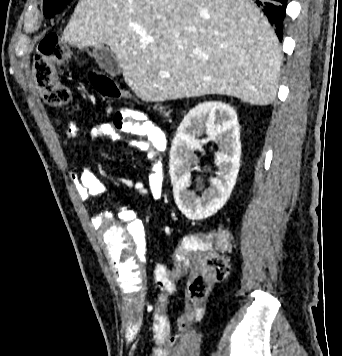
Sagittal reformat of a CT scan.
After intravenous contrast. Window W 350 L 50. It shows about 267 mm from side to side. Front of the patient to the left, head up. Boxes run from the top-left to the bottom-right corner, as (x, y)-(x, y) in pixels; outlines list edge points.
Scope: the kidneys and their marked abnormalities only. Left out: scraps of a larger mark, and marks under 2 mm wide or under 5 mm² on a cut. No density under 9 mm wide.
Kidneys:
Right kidney tissue: outline (207, 100) (221, 101) (228, 104) (236, 111) (237, 119) (241, 126) (242, 155) (237, 180) (229, 197) (223, 206) (209, 217) (203, 220) (194, 220) (189, 219) (183, 214) (173, 195) (172, 181) (169, 171) (170, 163) (168, 158) (170, 155) (169, 154) (175, 132) (185, 115) (196, 106).
No focal abnormality is marked in the right kidney on this image.